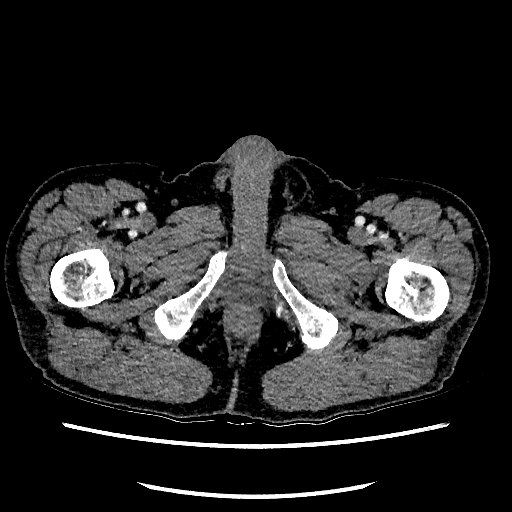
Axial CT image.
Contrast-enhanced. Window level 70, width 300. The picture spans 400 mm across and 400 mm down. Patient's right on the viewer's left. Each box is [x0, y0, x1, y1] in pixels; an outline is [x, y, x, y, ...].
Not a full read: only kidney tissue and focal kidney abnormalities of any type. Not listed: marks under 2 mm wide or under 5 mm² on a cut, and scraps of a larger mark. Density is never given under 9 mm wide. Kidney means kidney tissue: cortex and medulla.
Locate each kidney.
This slice is about 24 cm below the level of the kidneys and shows no kidney.
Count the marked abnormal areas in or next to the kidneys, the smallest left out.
None.